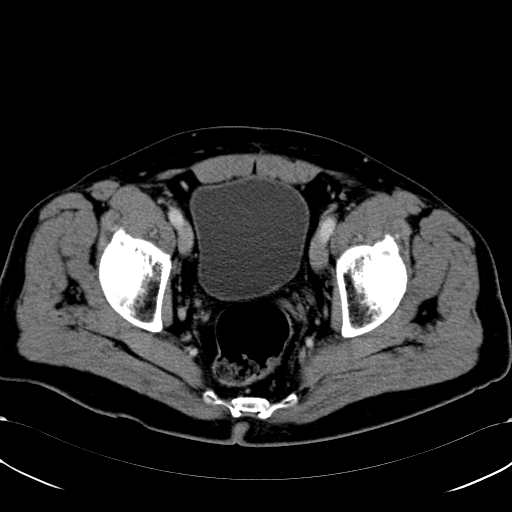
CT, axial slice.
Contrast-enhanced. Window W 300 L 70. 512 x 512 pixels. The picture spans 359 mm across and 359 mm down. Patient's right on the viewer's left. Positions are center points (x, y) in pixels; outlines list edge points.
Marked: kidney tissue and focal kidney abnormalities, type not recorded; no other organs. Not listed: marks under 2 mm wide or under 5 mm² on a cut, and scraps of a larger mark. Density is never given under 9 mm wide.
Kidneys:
No kidney is on this slice, which lies roughly 13 cm below the level of the kidneys.